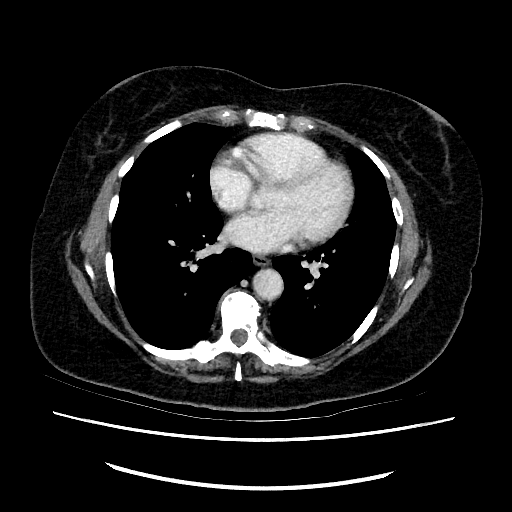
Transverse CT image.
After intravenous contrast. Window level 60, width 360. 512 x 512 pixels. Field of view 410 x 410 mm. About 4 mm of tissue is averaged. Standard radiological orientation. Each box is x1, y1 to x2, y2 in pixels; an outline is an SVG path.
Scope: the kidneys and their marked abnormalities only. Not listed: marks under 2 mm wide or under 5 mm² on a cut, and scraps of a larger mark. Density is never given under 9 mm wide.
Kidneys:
This slice is roughly 9 cm above the level of the kidneys and shows no kidney.